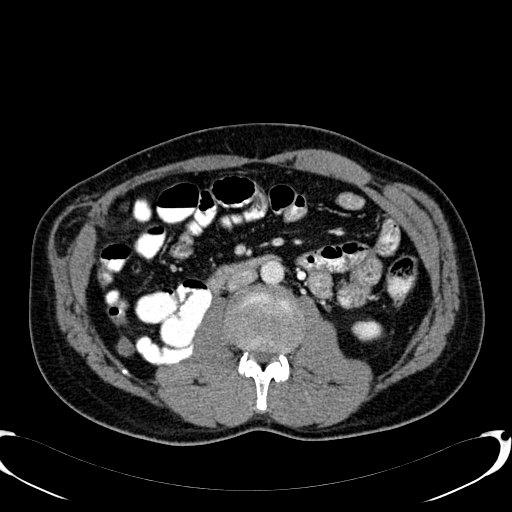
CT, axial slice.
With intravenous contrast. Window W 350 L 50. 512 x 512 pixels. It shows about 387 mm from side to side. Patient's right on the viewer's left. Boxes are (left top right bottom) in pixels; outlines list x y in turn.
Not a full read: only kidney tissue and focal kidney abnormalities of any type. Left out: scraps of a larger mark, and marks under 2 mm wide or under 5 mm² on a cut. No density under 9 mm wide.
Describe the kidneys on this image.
No right kidney on this image. The left renal parenchyma is at (351 319 384 342), at the level of its lower pole.
No focal abnormality is recorded in the left kidney on this cut.